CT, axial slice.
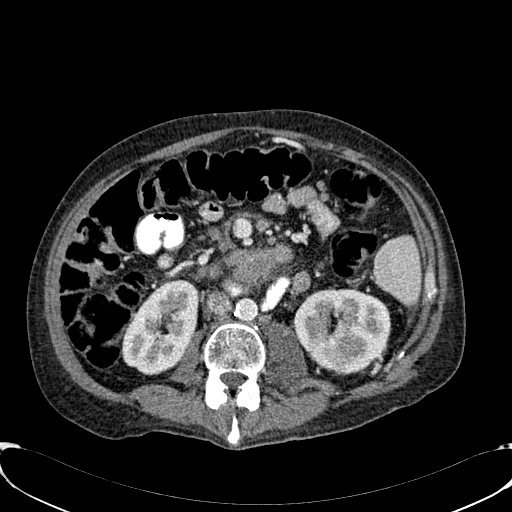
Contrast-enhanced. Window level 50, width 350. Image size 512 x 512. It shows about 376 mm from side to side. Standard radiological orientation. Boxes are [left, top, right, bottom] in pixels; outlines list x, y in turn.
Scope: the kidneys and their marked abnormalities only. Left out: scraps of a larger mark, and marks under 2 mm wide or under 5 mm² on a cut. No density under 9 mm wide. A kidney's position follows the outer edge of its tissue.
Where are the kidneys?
The right renal parenchyma is at [120, 279, 200, 375]. Left kidney tissue: [293, 288, 391, 374], cut through its lower pole.
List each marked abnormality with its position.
No lesion is recorded in either kidney on this cut.